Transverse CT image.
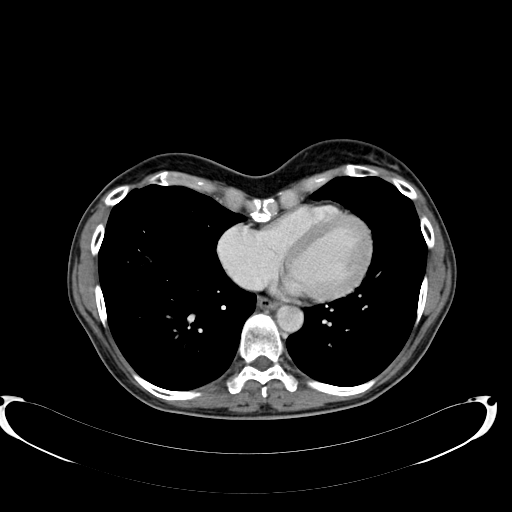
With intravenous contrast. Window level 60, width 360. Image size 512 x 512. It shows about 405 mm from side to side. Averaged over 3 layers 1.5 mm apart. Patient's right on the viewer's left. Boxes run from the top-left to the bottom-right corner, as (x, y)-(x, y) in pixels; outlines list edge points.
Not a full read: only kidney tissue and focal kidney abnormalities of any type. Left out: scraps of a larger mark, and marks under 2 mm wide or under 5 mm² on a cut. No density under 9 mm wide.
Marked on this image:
This slice is roughly 8 cm above the level of the kidney and shows no kidney.